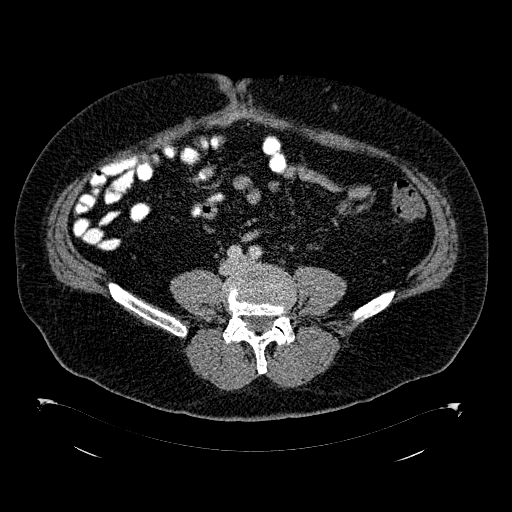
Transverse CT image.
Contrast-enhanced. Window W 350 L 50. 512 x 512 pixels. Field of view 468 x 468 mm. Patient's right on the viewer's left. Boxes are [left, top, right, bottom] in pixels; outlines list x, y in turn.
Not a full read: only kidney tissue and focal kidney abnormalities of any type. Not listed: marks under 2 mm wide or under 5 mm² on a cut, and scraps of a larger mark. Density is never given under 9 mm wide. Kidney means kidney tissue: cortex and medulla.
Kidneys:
This slice is about 5 cm below the level of the kidneys and shows no kidney.